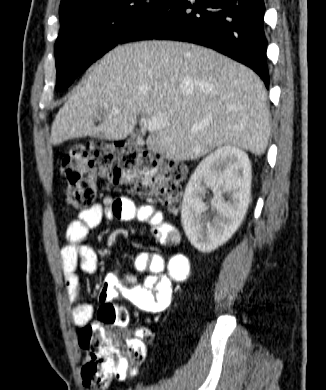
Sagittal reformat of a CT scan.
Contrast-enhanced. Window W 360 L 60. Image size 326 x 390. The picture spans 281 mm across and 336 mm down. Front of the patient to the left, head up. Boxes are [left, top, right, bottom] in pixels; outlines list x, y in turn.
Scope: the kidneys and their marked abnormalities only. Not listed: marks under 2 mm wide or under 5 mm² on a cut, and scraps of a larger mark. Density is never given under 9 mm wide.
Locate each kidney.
Right kidney [179, 144, 253, 256].
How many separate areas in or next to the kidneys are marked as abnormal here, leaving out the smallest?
None.
The right kidney shows no marked focal abnormality here.